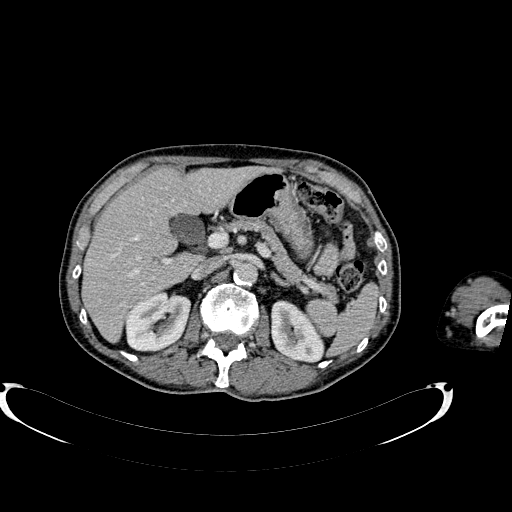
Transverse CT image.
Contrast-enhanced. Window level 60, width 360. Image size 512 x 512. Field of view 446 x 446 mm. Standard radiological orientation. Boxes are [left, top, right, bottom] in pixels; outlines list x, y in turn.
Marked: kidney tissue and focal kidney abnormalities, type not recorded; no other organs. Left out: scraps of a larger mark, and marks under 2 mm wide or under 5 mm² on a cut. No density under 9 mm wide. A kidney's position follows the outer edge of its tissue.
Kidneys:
Right kidney tissue: outline [159, 293, 167, 293, 168, 300, 176, 295, 177, 297, 183, 296, 190, 300, 191, 311, 187, 326, 183, 334, 174, 343, 164, 350, 134, 351, 137, 349, 131, 347, 128, 343, 127, 317, 134, 307, 141, 304, 145, 300, 153, 298]. Left kidney tissue: outline [278, 301, 286, 301, 294, 305, 299, 311, 306, 314, 313, 327, 318, 333, 324, 346, 324, 352, 321, 361, 317, 361, 315, 363, 298, 361, 283, 355, 276, 347, 272, 337, 271, 311, 273, 305], cut through its upper third.
No focal abnormality is marked in either kidney on this image.